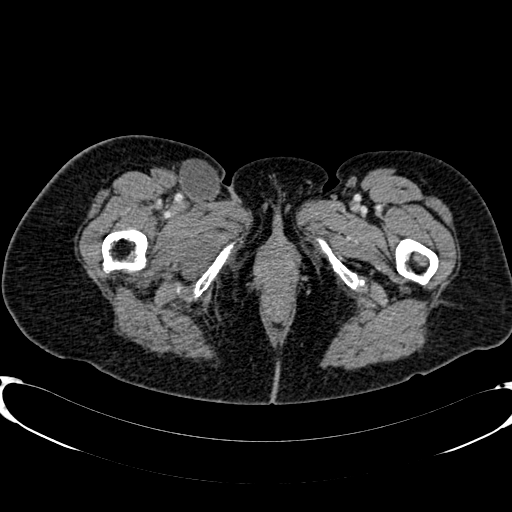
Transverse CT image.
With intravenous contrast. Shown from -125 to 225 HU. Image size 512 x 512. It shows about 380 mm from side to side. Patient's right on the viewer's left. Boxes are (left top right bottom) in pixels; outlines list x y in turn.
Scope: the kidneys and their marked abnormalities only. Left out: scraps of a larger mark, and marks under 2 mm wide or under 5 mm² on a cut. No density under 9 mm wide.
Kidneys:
The slice lies below the level of the kidneys, by roughly 21 cm; no kidney tissue is cut.